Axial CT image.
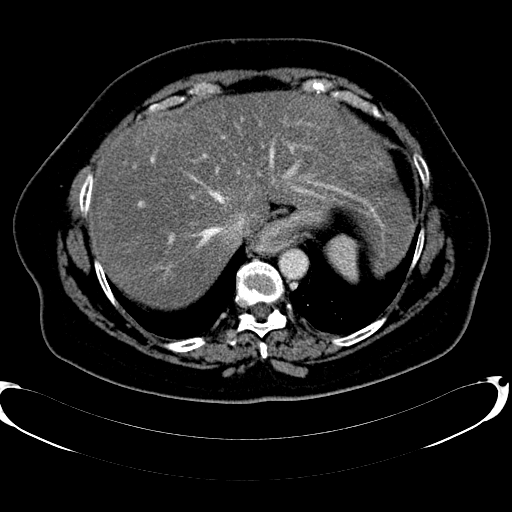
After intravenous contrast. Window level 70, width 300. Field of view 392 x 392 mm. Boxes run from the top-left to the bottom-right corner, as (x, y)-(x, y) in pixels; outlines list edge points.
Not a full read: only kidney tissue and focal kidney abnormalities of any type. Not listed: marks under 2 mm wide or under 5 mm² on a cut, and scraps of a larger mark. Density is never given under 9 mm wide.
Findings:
This slice is roughly 5 cm above the level of the kidneys and shows no kidney.